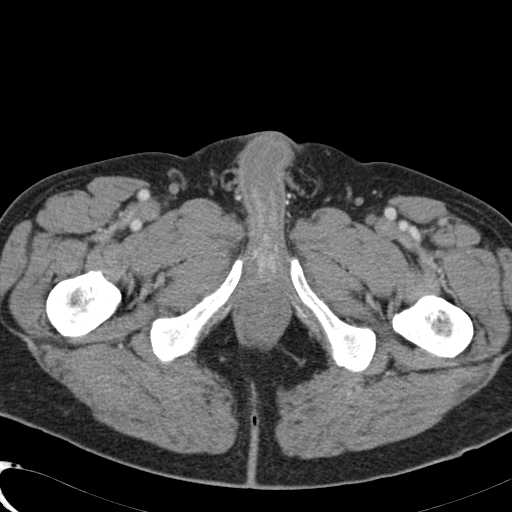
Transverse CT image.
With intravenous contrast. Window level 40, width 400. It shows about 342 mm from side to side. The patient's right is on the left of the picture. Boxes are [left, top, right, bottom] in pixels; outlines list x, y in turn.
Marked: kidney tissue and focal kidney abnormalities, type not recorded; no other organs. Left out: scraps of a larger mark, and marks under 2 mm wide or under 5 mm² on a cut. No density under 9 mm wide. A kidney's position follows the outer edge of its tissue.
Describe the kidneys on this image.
The slice lies below the level of the kidneys, by roughly 20 cm; no kidney tissue is cut.